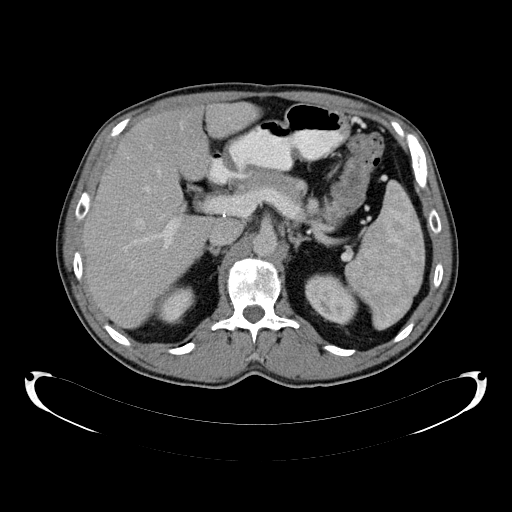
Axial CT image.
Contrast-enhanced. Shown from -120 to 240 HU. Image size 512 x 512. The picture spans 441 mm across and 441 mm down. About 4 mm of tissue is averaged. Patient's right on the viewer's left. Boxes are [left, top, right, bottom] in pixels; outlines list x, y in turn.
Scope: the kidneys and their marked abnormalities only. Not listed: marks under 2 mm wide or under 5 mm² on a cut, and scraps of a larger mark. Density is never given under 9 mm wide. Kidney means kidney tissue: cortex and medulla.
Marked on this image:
Right kidney tissue: outline [180, 288, 186, 289, 192, 288, 195, 295, 194, 303, 183, 313, 183, 315, 178, 320, 176, 320, 175, 322, 166, 322, 165, 320, 159, 318, 157, 315, 159, 305, 172, 291], at the level of its upper third. Left kidney tissue: outline [317, 274, 332, 275, 337, 277, 344, 284, 344, 286, 349, 292, 352, 293, 354, 296, 356, 303, 358, 304, 358, 308, 356, 309, 354, 317, 347, 324, 340, 325, 337, 323, 330, 322, 329, 320, 320, 316, 311, 307, 307, 297, 305, 296, 305, 283, 311, 276]; the slice crosses its upper third.
The right kidney shows no marked abnormality here.